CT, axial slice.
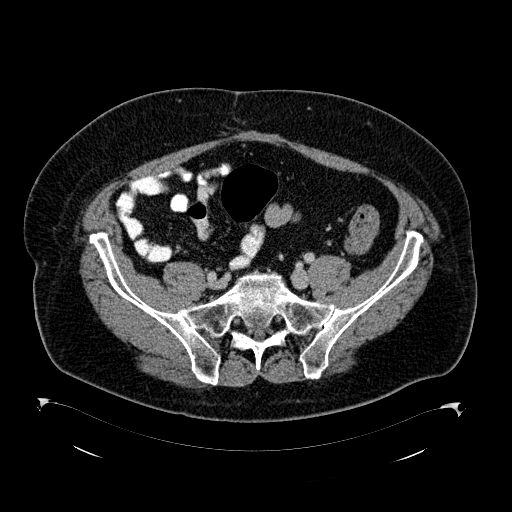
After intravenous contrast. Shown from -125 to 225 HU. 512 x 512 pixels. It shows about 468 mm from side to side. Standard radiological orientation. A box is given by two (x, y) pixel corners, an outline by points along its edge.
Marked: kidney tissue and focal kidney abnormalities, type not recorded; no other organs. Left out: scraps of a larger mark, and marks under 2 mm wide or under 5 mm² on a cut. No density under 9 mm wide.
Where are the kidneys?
This slice is about 10 cm below the level of the kidneys and shows no kidney.
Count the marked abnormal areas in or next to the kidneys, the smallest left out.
None.